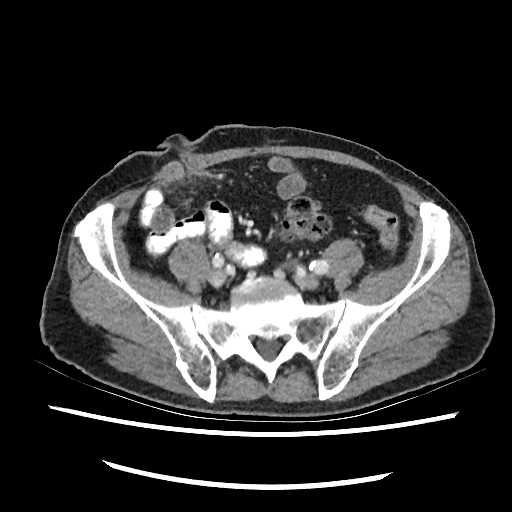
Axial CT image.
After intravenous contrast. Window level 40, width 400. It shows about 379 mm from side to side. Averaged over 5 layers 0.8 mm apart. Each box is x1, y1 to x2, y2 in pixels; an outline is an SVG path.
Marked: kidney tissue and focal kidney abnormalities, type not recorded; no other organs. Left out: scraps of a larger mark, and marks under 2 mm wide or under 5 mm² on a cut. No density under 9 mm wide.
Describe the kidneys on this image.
No kidney is on this slice, which lies about 9 cm below the level of the kidneys.